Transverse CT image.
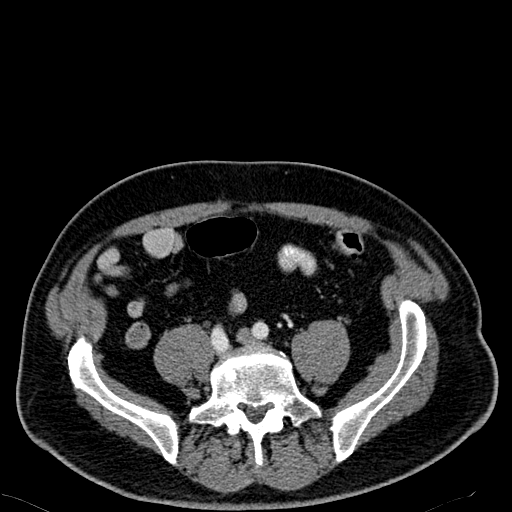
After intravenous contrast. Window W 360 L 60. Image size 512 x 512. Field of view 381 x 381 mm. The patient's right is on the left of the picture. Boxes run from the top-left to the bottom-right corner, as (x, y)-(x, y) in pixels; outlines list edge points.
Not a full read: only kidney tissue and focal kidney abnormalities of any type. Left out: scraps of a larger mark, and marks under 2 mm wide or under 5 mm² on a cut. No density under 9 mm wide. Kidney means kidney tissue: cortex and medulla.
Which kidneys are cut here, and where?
No kidney is on this slice, which lies roughly 7 cm below the level of the kidneys.
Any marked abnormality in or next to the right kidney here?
No.
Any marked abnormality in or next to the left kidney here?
No.